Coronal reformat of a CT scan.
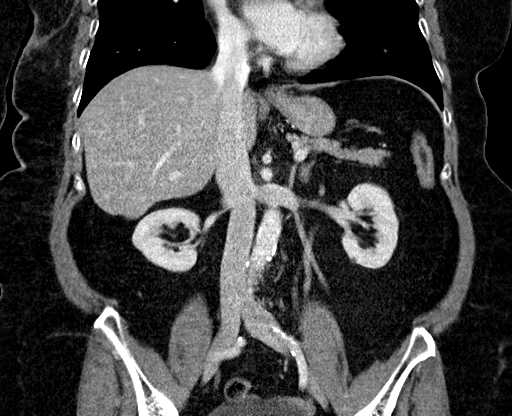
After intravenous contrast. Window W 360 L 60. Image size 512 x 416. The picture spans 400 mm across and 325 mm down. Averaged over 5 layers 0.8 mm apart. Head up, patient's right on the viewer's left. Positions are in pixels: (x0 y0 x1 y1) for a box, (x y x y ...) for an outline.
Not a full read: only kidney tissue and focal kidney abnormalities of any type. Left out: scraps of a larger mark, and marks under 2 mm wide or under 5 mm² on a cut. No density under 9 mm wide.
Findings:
Right kidney (130 207 199 273). Left kidney (341 182 400 271).
- 5 mm focal lesion of the left kidney, medial lower pole, at (350 256 358 264).
No focal lesion is recorded in the right kidney on this cut.